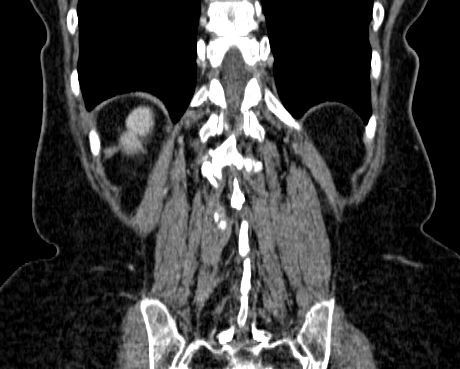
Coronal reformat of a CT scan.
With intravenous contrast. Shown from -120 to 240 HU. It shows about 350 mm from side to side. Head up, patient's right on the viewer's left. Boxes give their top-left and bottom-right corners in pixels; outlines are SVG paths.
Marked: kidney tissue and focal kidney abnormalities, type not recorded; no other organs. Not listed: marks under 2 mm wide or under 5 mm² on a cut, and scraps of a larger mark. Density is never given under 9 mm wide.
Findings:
Right kidney tissue: x1=117 y1=105 x2=155 y2=158. The left kidney is not seen on this cut.
No focal abnormality is marked in the right kidney on this image.